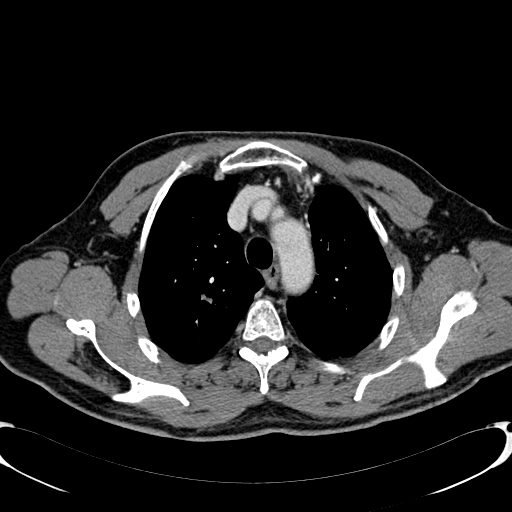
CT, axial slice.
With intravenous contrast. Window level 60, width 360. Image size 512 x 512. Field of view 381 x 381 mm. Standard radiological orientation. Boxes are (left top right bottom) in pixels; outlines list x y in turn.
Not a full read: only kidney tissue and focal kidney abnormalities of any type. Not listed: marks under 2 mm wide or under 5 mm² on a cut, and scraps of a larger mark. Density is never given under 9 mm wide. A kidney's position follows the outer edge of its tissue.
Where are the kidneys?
This slice is about 23 cm above the level of the kidneys and shows no kidney.
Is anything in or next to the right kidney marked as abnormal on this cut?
No.
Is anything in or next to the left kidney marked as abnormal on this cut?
No.